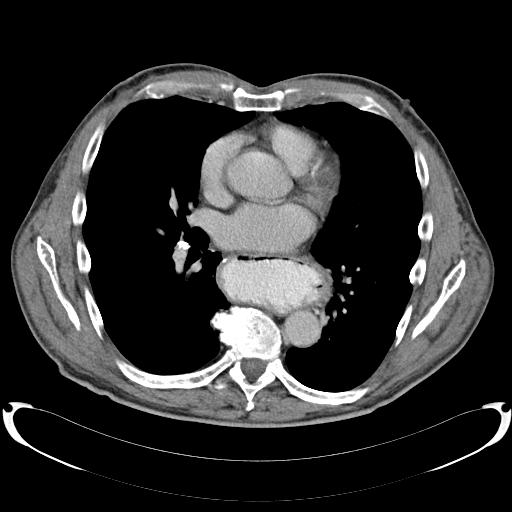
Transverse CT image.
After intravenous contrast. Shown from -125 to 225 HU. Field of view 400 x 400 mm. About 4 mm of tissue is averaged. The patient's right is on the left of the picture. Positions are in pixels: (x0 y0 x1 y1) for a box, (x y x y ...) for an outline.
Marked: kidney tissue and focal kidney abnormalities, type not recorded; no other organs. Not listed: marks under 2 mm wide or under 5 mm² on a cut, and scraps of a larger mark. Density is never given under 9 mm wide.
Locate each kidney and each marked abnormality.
No kidney is on this slice, which lies about 6 cm above the level of the kidneys.